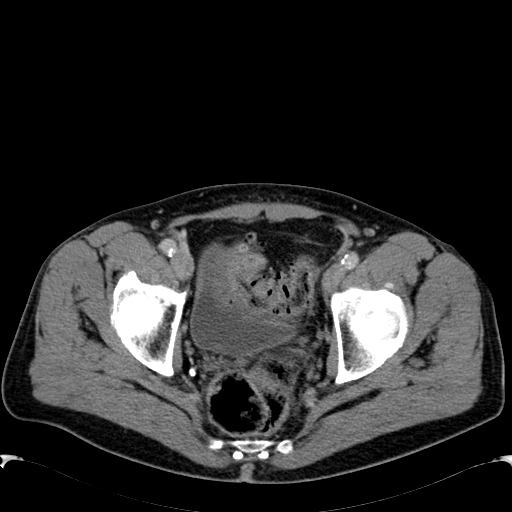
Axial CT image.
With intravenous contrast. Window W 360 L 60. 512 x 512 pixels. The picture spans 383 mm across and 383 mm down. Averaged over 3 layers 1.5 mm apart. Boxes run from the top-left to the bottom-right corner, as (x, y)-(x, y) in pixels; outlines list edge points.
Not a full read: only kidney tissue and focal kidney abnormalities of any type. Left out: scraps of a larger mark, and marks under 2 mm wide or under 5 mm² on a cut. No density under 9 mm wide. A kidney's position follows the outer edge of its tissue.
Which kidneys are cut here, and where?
This slice is about 15 cm below the level of the kidneys and shows no kidney.
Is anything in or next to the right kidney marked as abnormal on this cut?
No.
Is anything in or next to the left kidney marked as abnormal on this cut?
No.